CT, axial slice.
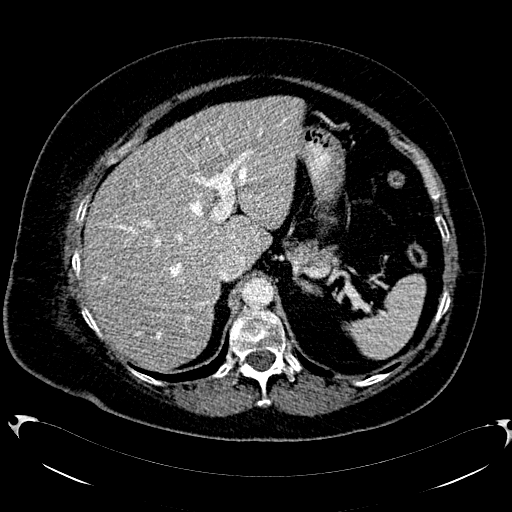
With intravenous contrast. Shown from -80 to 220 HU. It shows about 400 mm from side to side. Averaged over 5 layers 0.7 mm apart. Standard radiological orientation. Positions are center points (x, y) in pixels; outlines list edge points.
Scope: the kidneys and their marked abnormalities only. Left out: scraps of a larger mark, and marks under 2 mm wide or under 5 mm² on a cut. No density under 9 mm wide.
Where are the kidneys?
This slice is less than 3 cm above the level of the kidneys and shows no kidney.
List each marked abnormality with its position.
None.